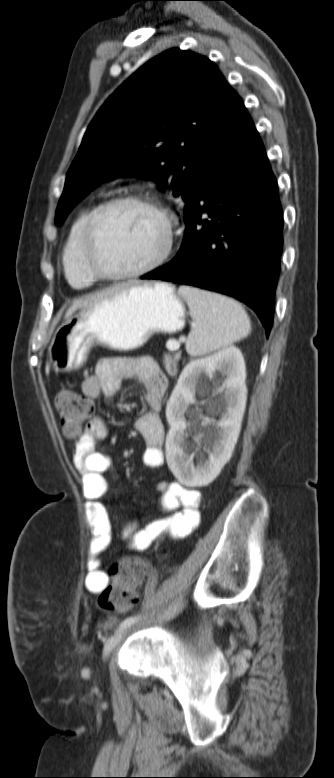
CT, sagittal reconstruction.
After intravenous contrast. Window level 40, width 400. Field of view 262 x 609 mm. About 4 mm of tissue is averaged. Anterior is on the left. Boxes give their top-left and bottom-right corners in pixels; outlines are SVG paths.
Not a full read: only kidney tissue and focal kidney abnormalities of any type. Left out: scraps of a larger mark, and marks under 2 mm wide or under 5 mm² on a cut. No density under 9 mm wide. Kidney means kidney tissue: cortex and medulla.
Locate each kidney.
Left kidney tissue: x1=163 y1=344 x2=249 y2=490.
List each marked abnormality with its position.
The left kidney shows no marked lesion here.